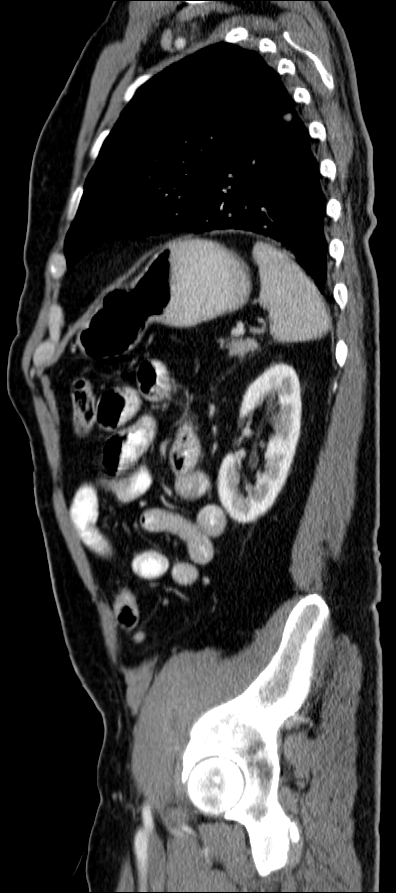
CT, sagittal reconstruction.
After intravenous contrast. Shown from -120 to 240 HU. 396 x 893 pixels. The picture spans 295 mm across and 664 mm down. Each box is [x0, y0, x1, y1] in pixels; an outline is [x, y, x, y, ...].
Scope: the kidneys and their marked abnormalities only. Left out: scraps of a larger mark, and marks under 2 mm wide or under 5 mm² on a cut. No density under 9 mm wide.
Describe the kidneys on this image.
The left renal parenchyma is at [216, 363, 304, 526].